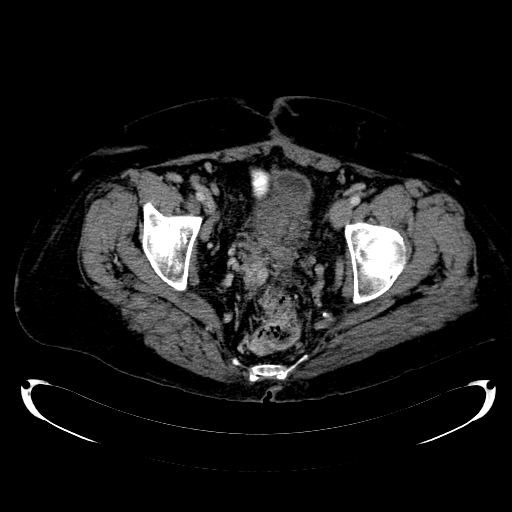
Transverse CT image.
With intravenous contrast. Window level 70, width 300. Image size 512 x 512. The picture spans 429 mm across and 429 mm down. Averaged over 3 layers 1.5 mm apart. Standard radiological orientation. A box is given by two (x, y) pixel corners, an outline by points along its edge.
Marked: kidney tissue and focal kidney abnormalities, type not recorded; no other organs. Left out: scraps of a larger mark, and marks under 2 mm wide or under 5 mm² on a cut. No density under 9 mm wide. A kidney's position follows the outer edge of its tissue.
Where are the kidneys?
The slice lies below the level of the kidney, by about 14 cm; no kidney tissue is cut.
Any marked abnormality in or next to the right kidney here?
No.
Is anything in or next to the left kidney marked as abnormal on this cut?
No.